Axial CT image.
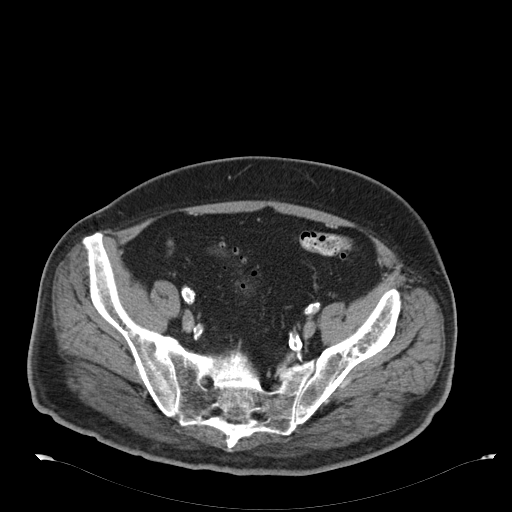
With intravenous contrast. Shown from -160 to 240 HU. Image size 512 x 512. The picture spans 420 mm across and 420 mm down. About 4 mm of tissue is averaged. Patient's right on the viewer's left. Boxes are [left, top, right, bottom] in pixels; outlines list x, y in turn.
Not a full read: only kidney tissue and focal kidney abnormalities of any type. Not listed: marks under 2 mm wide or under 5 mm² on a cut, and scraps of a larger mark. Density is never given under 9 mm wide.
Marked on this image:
The slice lies below the level of the kidneys, by about 12 cm; no kidney tissue is cut.